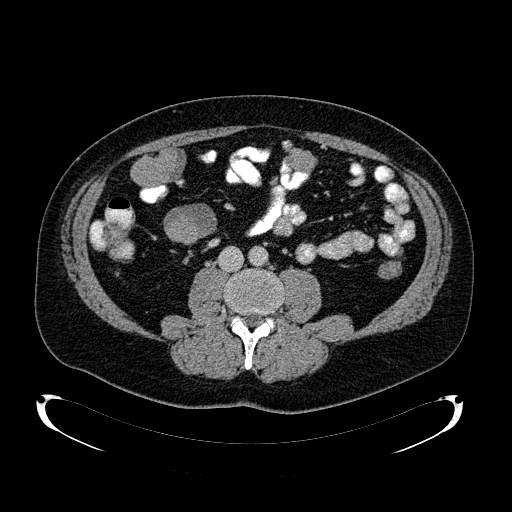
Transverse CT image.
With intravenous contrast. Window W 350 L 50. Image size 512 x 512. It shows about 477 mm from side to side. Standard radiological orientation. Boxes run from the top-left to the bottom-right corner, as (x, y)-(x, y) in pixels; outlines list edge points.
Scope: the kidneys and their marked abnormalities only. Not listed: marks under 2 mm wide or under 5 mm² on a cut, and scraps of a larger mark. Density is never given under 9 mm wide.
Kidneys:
This slice is less than 3 cm below the level of the kidneys and shows no kidney.